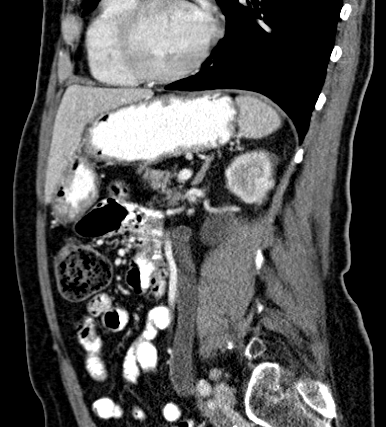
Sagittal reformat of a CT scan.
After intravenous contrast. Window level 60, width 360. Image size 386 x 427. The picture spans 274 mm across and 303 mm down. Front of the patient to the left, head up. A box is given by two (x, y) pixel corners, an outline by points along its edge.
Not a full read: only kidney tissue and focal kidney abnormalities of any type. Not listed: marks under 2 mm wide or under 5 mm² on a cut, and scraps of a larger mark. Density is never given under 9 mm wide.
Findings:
Left kidney tissue: outline (254, 150) (258, 150) (266, 154) (269, 157) (272, 164) (273, 188) (261, 205) (249, 204) (242, 201) (230, 192) (226, 186) (226, 170) (230, 163) (240, 154) (246, 151).
No abnormality is recorded in the left kidney on this cut.